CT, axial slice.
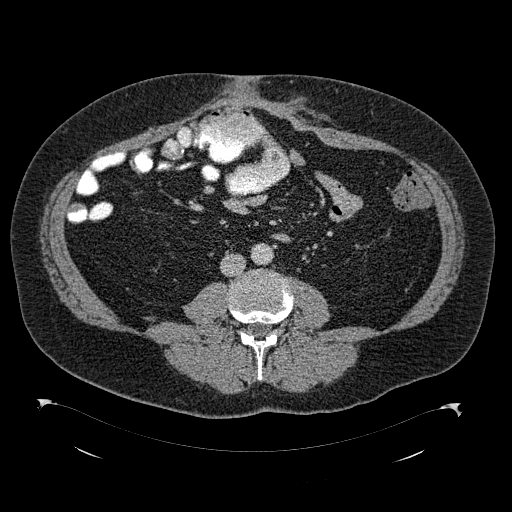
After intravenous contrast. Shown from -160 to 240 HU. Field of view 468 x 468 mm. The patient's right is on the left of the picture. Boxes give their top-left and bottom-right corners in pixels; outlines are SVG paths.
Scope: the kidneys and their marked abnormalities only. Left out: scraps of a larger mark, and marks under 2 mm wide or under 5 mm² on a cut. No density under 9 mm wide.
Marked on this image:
No kidney is on this slice, which lies less than 3 cm below the level of the kidneys.